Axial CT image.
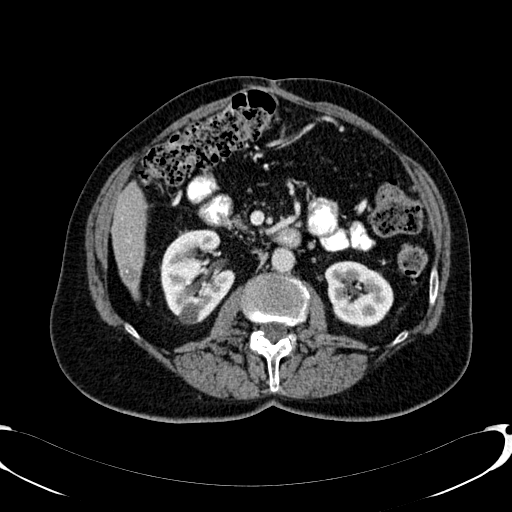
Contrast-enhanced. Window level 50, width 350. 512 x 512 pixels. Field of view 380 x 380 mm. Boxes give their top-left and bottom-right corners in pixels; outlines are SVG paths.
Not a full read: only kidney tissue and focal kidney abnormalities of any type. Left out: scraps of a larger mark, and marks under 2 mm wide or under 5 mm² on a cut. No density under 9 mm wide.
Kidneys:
Right kidney tissue: outline M194 231L216 232L217 234L215 235L219 240V245L216 249L212 251H201L197 254L196 257L200 264L196 275L189 282L190 289L193 292H200L202 290L204 283H206L219 272L233 273V283L229 288L228 293L226 291L217 306L201 322L196 324L194 323L198 319L200 313L199 305L197 303L189 302L181 310L180 318L174 310L172 312V309H170L168 306L166 298L167 296L162 286L161 280V264L166 249L177 238L181 237L186 233Z, cut through its interpolar region. Left kidney x1=324 y1=259 x2=396 y2=328.
| Finding and side | Description | Size on this cut | Attenuation | Position |
|---|---|---|---|---|
| focal lesion, right kidney | posterior part | 19 x 14 mm | mean about 20 HU, darker than the nearby kidney tissue (about 105 HU) | x1=179 y1=301 x2=201 y2=325 |